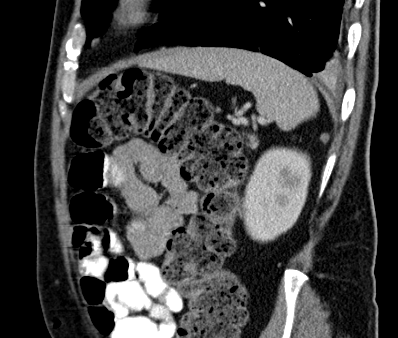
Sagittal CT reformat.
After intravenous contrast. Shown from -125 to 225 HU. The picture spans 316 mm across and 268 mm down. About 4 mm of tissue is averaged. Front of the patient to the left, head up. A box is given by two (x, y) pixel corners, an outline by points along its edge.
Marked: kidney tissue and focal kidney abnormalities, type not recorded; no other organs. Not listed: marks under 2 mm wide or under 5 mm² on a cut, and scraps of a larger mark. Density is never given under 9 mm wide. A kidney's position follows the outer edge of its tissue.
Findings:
Left kidney (241, 147)-(313, 243).
The left kidney shows no marked lesion here.